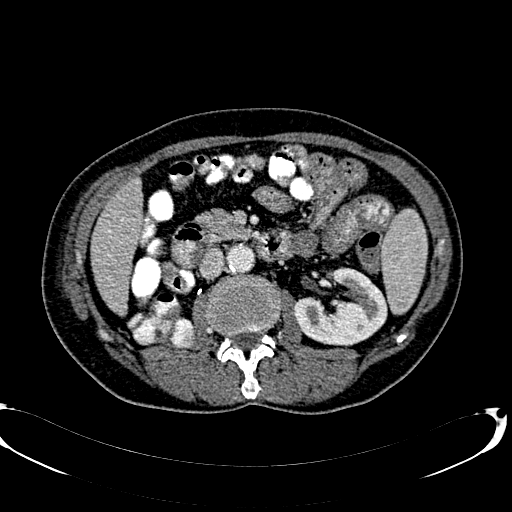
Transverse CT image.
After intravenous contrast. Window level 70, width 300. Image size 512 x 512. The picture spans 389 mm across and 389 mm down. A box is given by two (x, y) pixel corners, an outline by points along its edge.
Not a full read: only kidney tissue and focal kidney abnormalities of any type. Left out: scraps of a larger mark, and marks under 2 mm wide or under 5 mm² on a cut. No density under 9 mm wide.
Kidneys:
The right kidney is absent. Left kidney tissue: (293, 265)-(390, 348).
The left kidney shows no marked lesion here.